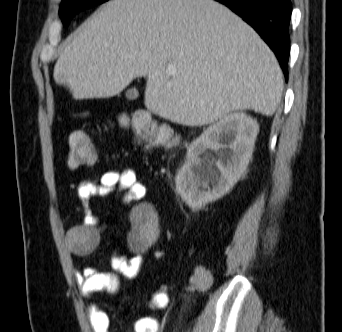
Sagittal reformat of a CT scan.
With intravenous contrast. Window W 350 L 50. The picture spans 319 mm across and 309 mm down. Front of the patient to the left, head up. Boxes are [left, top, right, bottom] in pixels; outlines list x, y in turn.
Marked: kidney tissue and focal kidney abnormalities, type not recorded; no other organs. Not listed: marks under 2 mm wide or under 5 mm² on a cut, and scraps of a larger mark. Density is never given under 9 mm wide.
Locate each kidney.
Right kidney tissue: outline [235, 112, 249, 115, 255, 121, 259, 128, 252, 149, 251, 158, 247, 167, 247, 172, 244, 172, 241, 175, 240, 179, 235, 183, 232, 188, 220, 199, 218, 199, 203, 209, 194, 211, 187, 206, 181, 199, 176, 188, 175, 178, 180, 163, 186, 156, 188, 146, 205, 130, 223, 117].
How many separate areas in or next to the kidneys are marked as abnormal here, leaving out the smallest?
None to list on this cut.